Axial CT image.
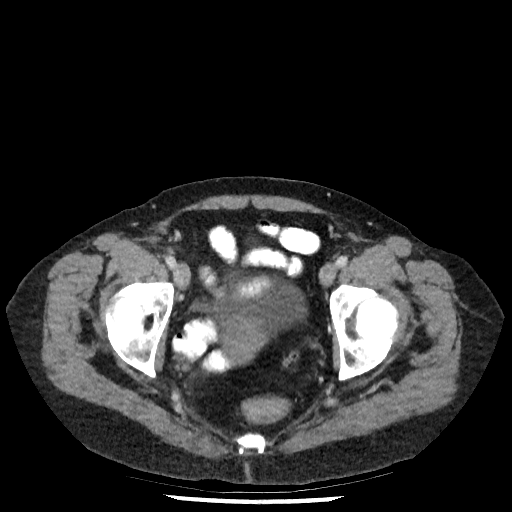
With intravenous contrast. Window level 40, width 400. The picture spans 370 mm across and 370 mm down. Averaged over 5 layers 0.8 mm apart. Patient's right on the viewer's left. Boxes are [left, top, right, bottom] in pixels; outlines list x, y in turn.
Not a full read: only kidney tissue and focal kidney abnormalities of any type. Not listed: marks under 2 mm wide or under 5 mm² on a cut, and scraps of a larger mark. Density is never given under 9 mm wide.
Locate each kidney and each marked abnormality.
This slice is about 12 cm below the level of the kidneys and shows no kidney.